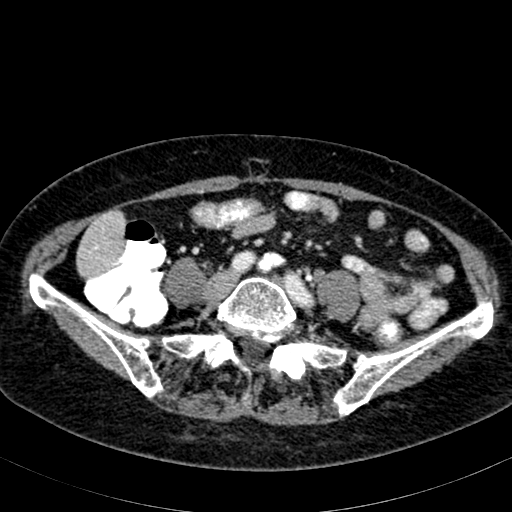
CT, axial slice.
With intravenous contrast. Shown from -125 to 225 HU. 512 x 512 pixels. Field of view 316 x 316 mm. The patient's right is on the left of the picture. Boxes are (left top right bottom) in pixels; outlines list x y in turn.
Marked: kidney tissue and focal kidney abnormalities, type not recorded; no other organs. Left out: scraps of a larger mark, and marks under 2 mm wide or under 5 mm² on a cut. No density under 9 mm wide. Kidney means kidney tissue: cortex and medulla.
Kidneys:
No kidney is on this slice, which lies about 6 cm below the level of the kidneys.